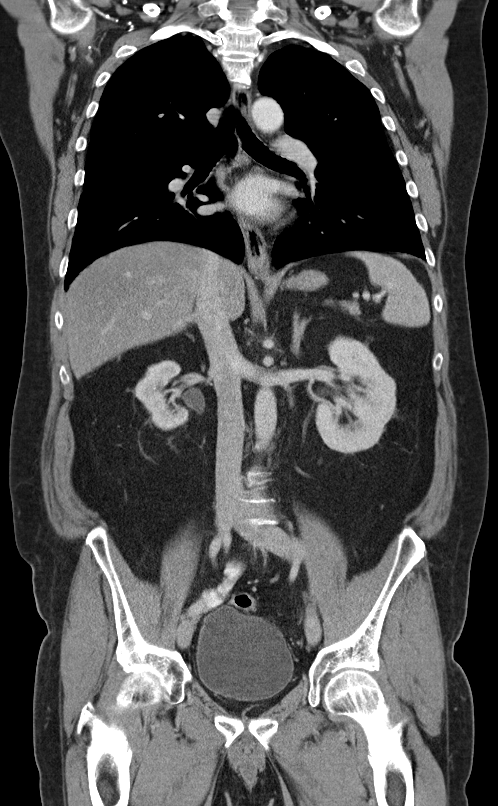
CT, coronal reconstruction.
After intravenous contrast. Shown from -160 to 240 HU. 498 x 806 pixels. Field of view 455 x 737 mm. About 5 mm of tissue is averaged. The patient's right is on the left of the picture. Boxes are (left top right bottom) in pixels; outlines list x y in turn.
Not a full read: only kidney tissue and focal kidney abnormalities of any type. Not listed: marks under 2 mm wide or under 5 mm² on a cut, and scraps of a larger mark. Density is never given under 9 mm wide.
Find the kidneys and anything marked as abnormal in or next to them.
Right kidney tissue: (133 359 190 432). Left kidney (313 336 398 456).
No focal abnormality is marked in either kidney on this image.